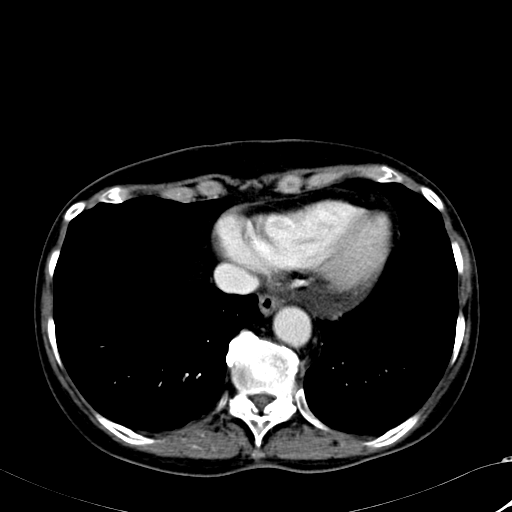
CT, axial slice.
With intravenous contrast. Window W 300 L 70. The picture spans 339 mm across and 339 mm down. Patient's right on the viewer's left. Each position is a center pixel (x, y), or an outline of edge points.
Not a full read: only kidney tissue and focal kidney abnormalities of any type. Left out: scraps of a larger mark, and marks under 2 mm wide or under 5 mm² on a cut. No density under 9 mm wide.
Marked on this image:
The slice lies above the level of the kidney, by roughly 5 cm; no kidney tissue is cut.